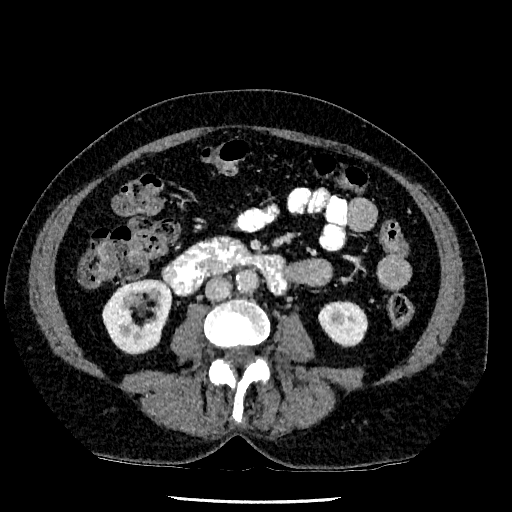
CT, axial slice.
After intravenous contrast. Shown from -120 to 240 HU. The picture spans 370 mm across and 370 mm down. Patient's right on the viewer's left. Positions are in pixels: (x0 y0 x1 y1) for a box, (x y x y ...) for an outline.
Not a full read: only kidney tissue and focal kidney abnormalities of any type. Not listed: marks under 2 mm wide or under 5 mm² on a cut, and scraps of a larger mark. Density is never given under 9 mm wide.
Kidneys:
Right kidney tissue: (101 278 173 354). The left renal parenchyma is at (318 300 369 348); the slice crosses its lower third.
No focal abnormality is marked in either kidney on this image.